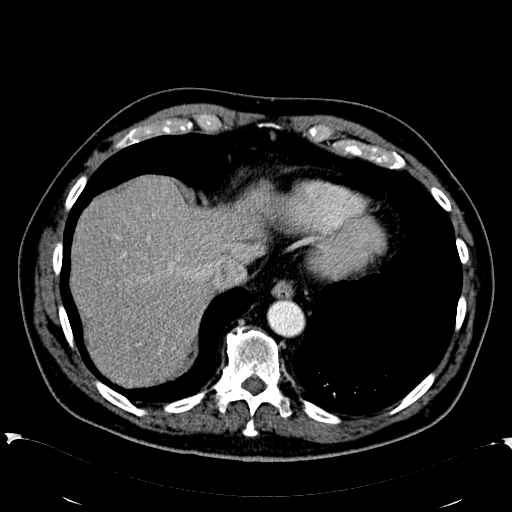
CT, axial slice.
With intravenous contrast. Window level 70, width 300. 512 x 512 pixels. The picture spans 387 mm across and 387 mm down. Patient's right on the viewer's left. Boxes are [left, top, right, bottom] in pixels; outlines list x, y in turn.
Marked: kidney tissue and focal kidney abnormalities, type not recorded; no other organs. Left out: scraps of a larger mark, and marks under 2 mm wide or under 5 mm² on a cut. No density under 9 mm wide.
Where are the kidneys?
No kidney is on this slice, which lies roughly 4 cm above the level of the kidneys.
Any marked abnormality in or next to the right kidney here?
No.
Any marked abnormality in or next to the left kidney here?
No.